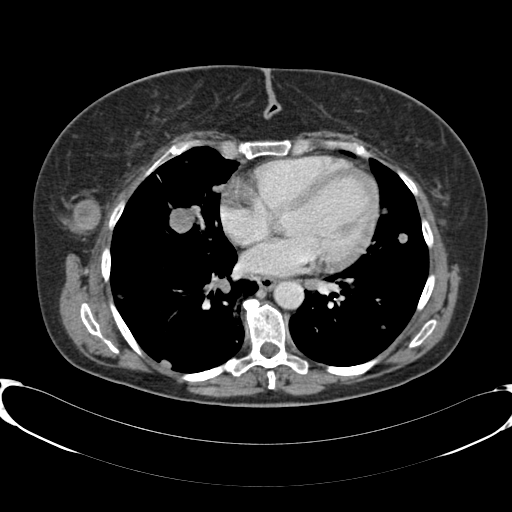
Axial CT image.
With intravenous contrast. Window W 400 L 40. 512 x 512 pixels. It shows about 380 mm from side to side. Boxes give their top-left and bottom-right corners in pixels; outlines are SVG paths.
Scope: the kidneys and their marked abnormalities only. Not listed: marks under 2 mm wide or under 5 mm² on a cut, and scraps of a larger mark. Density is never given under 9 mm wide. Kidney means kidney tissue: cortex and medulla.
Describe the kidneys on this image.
This slice is about 8 cm above the level of the kidneys and shows no kidney.